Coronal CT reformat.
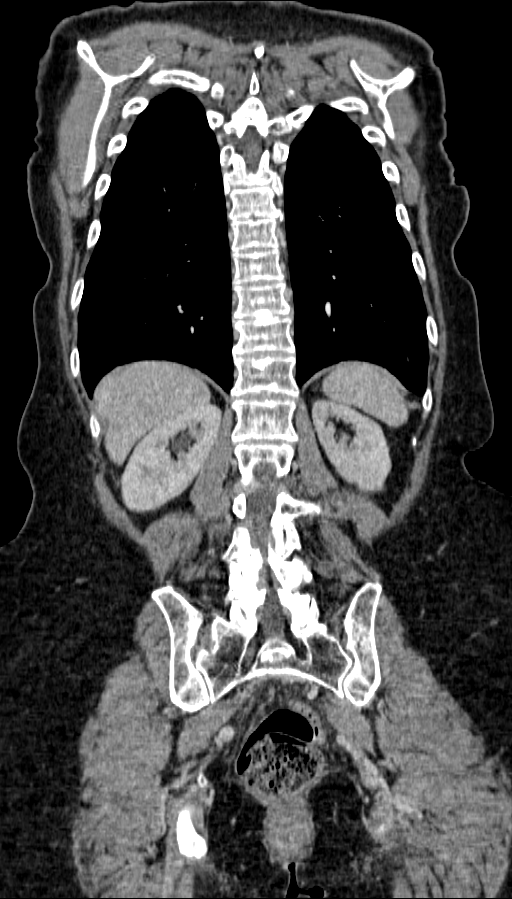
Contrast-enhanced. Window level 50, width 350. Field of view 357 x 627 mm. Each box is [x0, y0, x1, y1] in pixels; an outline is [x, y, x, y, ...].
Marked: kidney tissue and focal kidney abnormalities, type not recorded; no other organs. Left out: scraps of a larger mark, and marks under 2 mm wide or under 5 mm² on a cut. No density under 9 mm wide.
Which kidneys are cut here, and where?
Right kidney tissue: outline [207, 402, 218, 407, 221, 411, 221, 415, 220, 424, 217, 431, 217, 437, 214, 442, 214, 445, 209, 451, 209, 454, 205, 462, 202, 464, 202, 467, 196, 473, 196, 475, 188, 486, 177, 497, 174, 497, 171, 501, 168, 501, 165, 505, 160, 506, 155, 510, 133, 510, 130, 508, 123, 496, 122, 475, 128, 465, 129, 460, 143, 439, 143, 437, 151, 432, 152, 429, 155, 428, 158, 424, 161, 424, 165, 420, 174, 417, 178, 413, 186, 409, 203, 407, 206, 405]. Left kidney tissue: outline [319, 400, 331, 400, 333, 402, 339, 402, 346, 407, 350, 407, 356, 411, 359, 411, 361, 415, 365, 415, 373, 420, 381, 428, 383, 436, 386, 439, 387, 446, 389, 448, 390, 469, 383, 486, 379, 490, 366, 490, 364, 488, 359, 488, 352, 482, 345, 480, 328, 458, 326, 451, 318, 440, 312, 414, 314, 403].
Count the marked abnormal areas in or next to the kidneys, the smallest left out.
None.
No focal abnormality is marked in either kidney on this image.